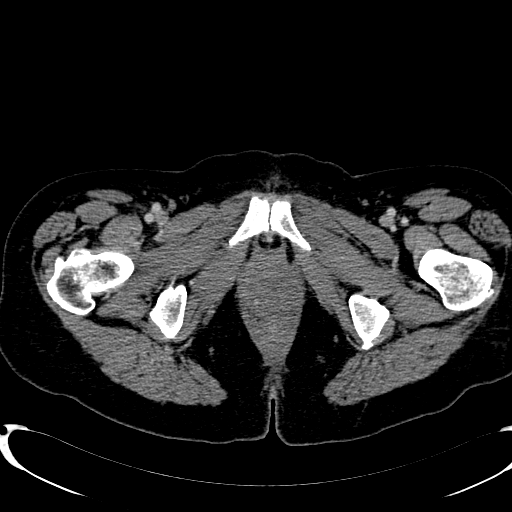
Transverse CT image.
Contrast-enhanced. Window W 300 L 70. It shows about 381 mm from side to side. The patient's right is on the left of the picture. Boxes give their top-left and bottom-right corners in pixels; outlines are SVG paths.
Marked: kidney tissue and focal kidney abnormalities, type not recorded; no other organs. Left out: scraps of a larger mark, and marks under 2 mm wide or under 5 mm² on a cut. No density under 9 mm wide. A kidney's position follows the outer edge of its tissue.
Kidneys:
This slice is about 19 cm below the level of the kidneys and shows no kidney.